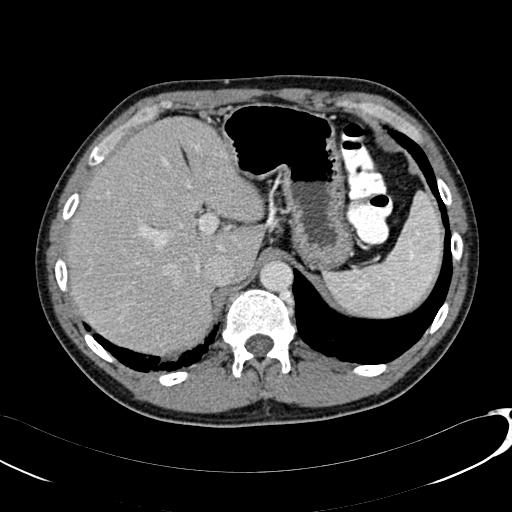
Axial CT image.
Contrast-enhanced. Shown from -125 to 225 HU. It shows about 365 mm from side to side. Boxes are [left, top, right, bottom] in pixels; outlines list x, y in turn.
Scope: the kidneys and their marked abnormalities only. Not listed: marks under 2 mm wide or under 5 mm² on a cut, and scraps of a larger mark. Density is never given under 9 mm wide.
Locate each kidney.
No kidney is on this slice, which lies less than 3 cm above the level of the kidneys.
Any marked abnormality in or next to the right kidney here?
No.
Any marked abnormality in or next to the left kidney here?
No.